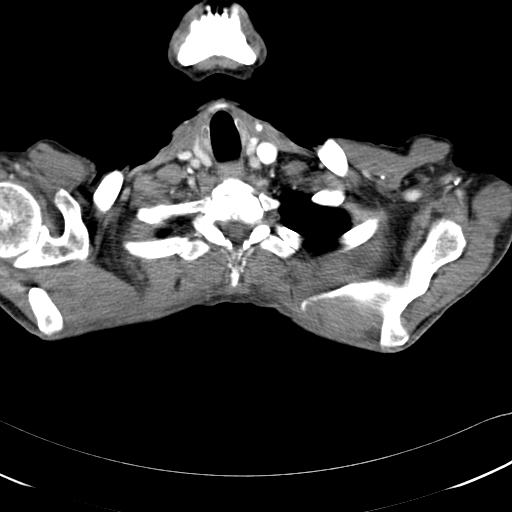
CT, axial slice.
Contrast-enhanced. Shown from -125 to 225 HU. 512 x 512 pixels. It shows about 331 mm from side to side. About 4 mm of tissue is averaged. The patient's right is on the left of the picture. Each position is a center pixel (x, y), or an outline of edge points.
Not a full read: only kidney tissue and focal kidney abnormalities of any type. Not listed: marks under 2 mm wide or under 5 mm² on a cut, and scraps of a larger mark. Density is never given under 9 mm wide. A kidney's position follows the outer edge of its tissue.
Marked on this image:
No kidney is on this slice, which lies roughly 23 cm above the level of the kidneys.